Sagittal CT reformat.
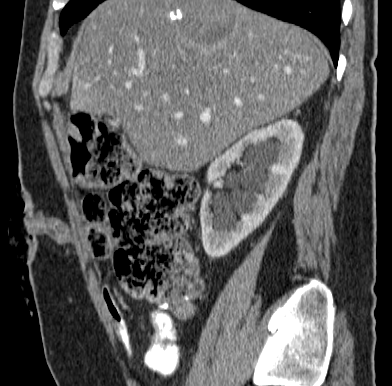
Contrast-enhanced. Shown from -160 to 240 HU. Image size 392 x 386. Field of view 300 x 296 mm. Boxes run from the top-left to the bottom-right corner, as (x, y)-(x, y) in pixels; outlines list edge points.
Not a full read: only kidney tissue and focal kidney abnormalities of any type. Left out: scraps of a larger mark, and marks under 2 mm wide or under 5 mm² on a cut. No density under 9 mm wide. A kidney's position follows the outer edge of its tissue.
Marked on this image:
The right renal parenchyma is at (198, 116)-(306, 261).
No focal lesion is recorded in the right kidney on this cut.